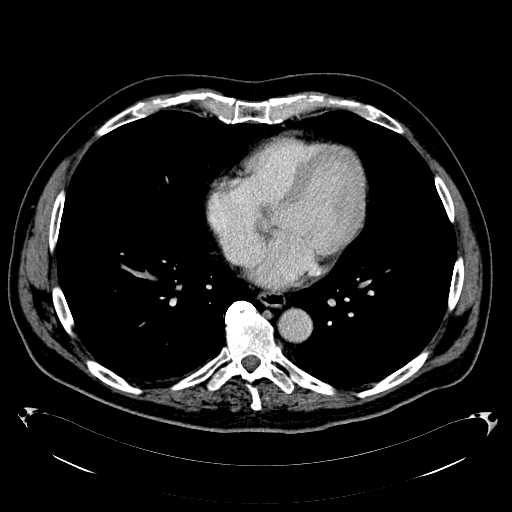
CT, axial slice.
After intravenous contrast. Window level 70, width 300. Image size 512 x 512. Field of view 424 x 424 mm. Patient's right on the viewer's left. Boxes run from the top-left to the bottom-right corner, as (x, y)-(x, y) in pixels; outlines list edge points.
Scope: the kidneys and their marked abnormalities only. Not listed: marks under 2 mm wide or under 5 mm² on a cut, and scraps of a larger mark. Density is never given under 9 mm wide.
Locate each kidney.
No kidney is on this slice, which lies roughly 10 cm above the level of the kidney.
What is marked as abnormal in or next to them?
None.